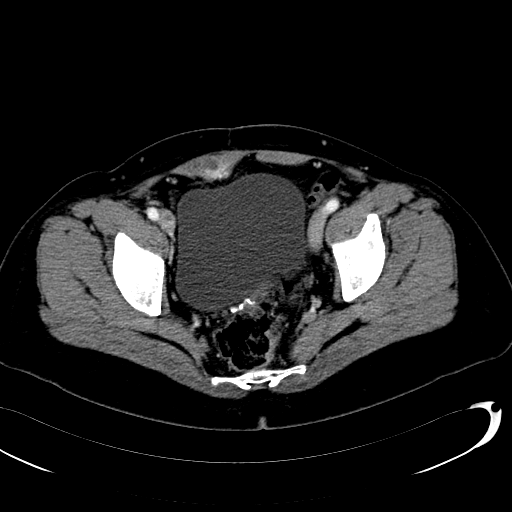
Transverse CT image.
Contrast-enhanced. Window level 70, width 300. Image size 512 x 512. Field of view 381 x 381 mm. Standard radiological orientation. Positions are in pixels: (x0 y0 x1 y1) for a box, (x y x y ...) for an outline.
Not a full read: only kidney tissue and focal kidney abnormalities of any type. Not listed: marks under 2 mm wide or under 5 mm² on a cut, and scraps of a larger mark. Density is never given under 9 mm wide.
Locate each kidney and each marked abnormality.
The slice lies below the level of the kidneys, by roughly 12 cm; no kidney tissue is cut.